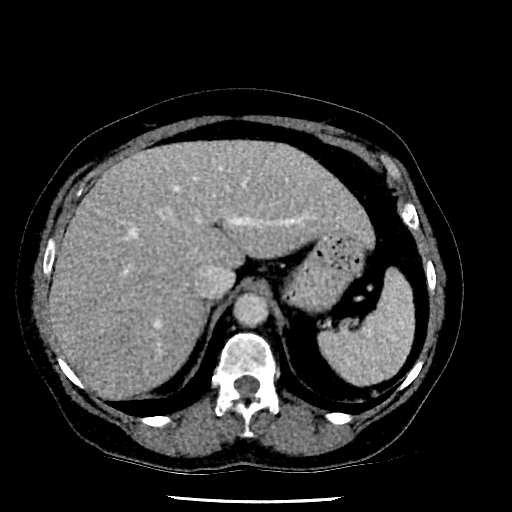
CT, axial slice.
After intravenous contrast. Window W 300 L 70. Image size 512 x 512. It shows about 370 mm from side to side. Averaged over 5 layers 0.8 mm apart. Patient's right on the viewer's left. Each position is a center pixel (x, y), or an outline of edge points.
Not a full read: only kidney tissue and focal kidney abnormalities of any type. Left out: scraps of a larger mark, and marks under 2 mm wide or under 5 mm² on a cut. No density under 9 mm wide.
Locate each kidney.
The slice lies above the level of the kidneys, by less than 3 cm; no kidney tissue is cut.
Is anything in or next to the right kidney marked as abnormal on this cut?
No.
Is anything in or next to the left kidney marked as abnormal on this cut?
No.